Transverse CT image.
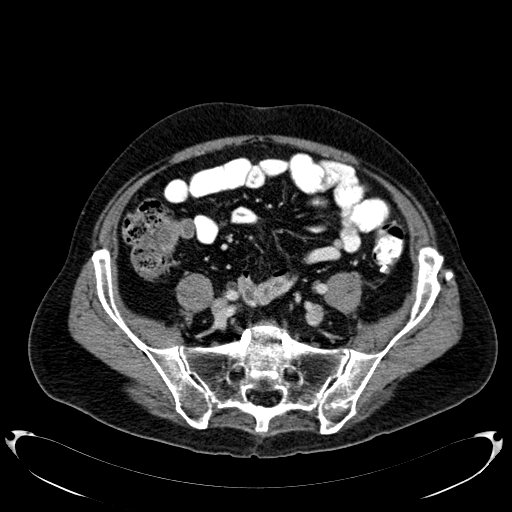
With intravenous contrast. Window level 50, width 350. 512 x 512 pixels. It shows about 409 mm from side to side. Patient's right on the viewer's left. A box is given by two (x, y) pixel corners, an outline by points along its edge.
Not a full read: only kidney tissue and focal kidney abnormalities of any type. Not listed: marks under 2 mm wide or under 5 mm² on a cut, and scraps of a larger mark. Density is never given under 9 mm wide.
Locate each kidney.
This slice is about 8 cm below the level of the kidneys and shows no kidney.
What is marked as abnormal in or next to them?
None.